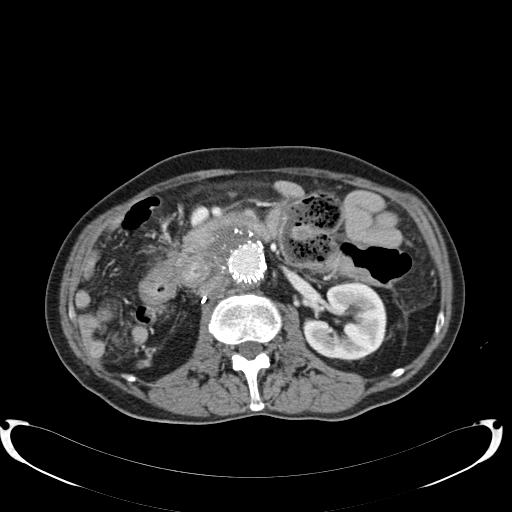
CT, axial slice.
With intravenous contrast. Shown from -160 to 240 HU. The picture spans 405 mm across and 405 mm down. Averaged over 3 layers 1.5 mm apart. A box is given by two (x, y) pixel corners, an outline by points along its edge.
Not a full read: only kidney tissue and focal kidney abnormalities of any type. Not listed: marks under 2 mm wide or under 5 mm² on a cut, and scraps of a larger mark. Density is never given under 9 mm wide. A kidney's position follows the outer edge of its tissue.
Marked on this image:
The right renal fossa holds no kidney. Left kidney tissue: outline (349, 283) (363, 283) (366, 286) (372, 288) (381, 298) (384, 310) (386, 311) (386, 332) (384, 333) (383, 343) (372, 354) (362, 359) (346, 360) (325, 357) (324, 355) (317, 353) (308, 344) (305, 332) (303, 331) (303, 325) (305, 324) (306, 320) (319, 320) (326, 322) (337, 335) (342, 338) (345, 334) (345, 325) (349, 322) (354, 322) (355, 317) (360, 312) (362, 312) (363, 310) (360, 306) (357, 307) (353, 305) (346, 309) (334, 308) (332, 304) (327, 300) (327, 292) (332, 287); the slice crosses its mid portion.
Abnormality of the left kidney, anterior part, 12 x 10 mm, at (346, 304)-(364, 318); about 5 HU inside, near water density.